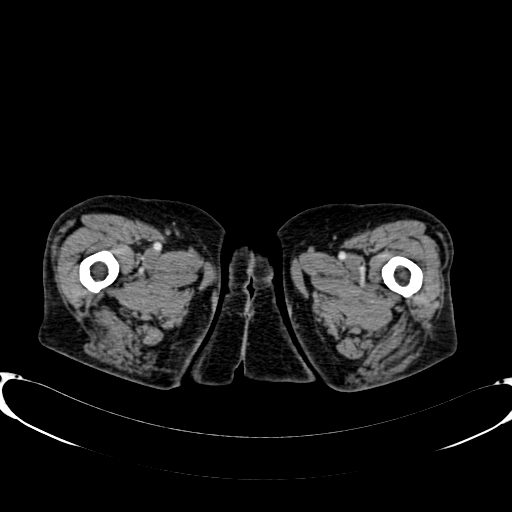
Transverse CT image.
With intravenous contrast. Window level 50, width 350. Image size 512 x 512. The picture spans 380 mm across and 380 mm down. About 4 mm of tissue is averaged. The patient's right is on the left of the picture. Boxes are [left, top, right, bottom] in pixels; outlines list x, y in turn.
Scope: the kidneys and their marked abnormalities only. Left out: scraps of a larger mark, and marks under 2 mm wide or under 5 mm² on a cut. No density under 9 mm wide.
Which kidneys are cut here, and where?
No kidney is on this slice, which lies about 22 cm below the level of the kidney.
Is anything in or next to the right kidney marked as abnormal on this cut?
No.
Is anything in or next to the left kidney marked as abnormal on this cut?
No.